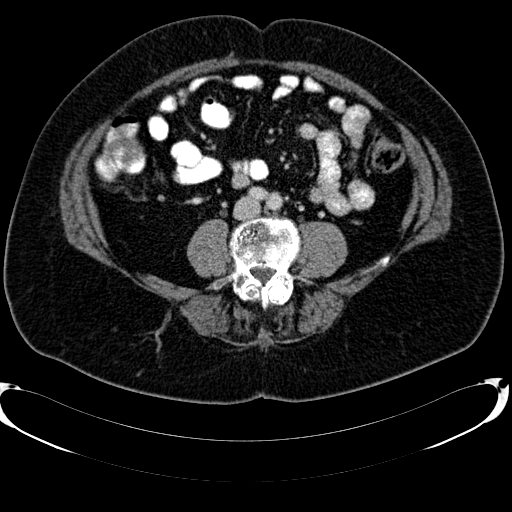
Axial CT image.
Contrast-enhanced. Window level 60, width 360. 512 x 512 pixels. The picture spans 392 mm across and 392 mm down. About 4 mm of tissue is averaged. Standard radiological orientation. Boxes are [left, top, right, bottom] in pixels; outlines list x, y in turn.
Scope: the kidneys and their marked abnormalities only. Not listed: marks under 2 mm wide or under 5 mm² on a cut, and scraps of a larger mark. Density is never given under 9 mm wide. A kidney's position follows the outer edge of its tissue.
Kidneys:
This slice is less than 3 cm below the level of the kidneys and shows no kidney.